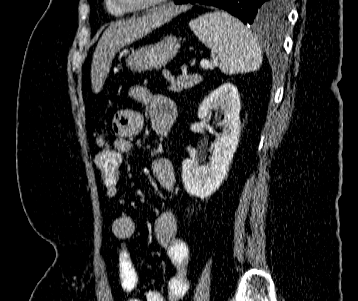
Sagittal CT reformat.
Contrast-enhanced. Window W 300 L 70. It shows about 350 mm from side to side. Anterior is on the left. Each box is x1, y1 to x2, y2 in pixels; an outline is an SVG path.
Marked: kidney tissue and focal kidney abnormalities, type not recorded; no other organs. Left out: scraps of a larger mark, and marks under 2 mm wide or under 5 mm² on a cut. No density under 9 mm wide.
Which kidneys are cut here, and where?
Left kidney tissue: outline M225 83H232L236 86L237 93L239 95L240 135L227 172L221 184L208 197H198L188 192V190L186 189L183 181V162L187 158H194L197 160L199 169L200 168V166H208L210 164V158L213 154L212 151L217 140L215 134L221 129V121L225 117L221 112L222 110L219 108L213 109L208 115L207 120H201L197 113L200 104L219 86H222Z.
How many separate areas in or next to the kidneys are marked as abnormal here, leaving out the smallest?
None.
No focal abnormality is marked in the left kidney on this image.